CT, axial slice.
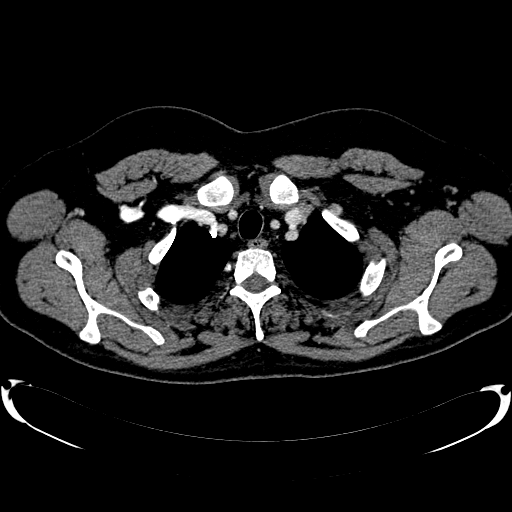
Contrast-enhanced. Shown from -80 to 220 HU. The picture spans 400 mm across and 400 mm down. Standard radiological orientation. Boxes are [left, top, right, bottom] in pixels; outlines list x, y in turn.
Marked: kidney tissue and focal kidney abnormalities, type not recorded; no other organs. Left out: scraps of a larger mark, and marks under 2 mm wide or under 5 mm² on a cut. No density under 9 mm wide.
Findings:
This slice is about 26 cm above the level of the kidneys and shows no kidney.